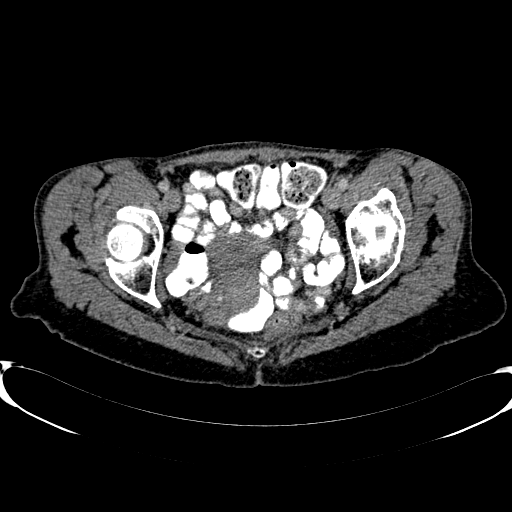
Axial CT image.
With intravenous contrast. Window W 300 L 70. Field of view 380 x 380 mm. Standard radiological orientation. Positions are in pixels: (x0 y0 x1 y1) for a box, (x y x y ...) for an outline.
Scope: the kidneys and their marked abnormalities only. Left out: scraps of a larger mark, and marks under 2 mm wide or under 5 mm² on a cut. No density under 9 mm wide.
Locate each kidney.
The slice lies below the level of the kidneys, by roughly 13 cm; no kidney tissue is cut.
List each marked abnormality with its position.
None.